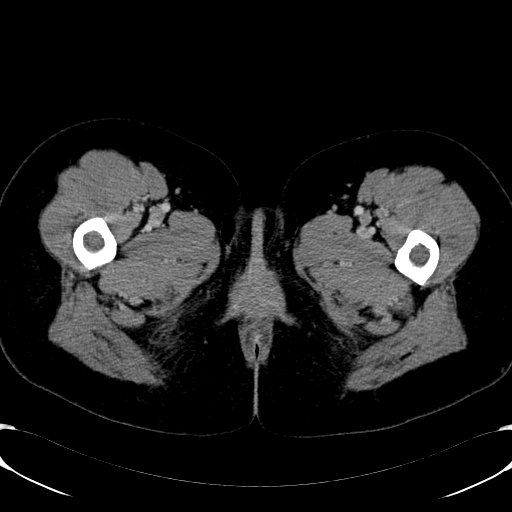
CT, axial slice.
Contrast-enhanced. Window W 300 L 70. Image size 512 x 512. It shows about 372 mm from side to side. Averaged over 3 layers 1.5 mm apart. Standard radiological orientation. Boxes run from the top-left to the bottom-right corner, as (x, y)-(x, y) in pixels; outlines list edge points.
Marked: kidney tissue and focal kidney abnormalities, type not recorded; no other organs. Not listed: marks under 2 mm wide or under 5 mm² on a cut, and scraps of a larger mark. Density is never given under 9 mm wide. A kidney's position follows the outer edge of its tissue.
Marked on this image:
This slice is about 22 cm below the level of the kidneys and shows no kidney.